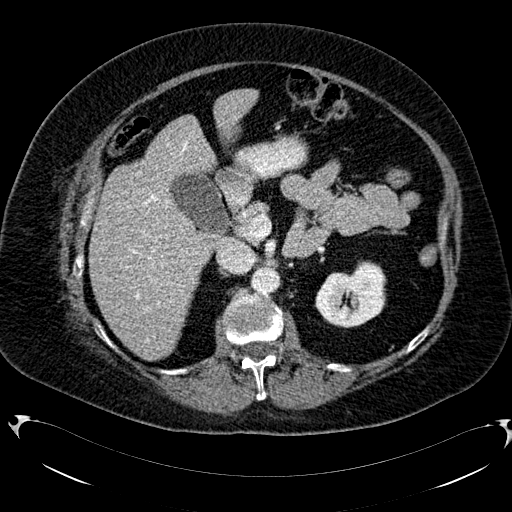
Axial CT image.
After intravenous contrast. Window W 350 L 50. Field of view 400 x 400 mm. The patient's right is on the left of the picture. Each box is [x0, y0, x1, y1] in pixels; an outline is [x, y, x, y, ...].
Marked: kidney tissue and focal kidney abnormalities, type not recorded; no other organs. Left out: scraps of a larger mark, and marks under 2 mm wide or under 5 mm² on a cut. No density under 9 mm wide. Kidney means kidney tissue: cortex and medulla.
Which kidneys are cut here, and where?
No right kidney on this image. Left kidney tissue: [314, 260, 387, 328], at the level of its upper pole.
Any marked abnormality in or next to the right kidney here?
No.
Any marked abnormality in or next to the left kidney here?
No. No focal lesion is recorded in the left kidney on this cut.